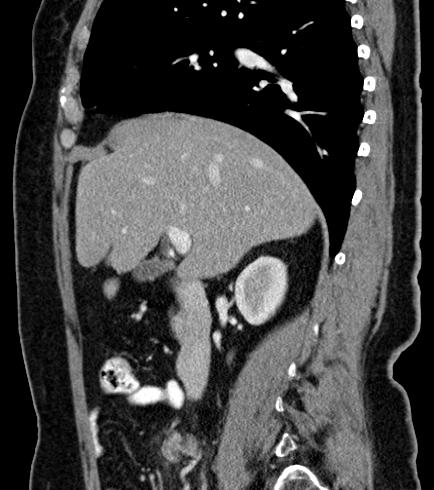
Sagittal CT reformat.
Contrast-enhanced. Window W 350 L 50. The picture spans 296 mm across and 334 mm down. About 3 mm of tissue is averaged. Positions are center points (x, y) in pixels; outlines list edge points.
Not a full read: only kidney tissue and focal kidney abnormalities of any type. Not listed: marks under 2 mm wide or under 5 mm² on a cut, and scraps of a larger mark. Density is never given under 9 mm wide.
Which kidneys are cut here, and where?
Right kidney tissue: outline (263, 254) (268, 254) (283, 262) (286, 268) (286, 290) (283, 299) (274, 314) (263, 324) (255, 326) (250, 324) (239, 312) (238, 305) (235, 299) (235, 288) (236, 282) (242, 271).
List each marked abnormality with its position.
No focal abnormality is marked in the right kidney on this image.